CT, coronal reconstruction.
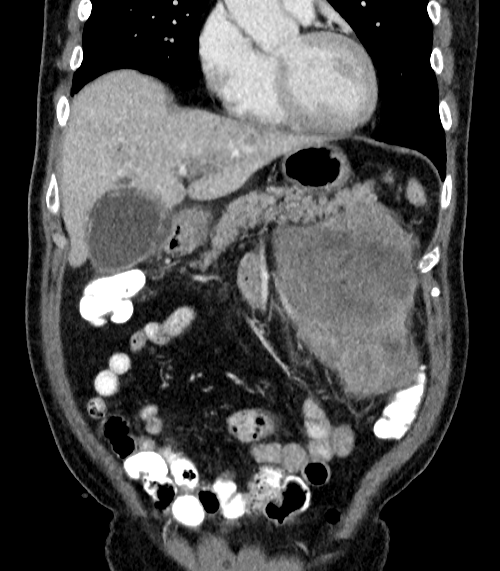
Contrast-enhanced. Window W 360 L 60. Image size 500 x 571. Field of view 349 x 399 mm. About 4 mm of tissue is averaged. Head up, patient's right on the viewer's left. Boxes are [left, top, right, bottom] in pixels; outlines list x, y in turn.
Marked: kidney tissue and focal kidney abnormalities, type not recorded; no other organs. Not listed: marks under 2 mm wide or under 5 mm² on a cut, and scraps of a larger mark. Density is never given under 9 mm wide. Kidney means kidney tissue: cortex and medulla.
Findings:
The right kidney is not seen on this cut. No left kidney tissue is outlined on this cut, only the focal lesion.
- The left kidney has a focal lesion of 143 mm, outline [353, 205, 379, 205, 384, 207, 384, 211, 398, 223, 401, 229, 411, 239, 414, 273, 417, 287, 417, 298, 410, 309, 410, 316, 407, 322, 416, 348, 414, 357, 414, 360, 416, 363, 415, 368, 413, 369, 416, 375, 410, 378, 408, 380, 411, 383, 411, 386, 391, 389, 369, 398, 356, 399, 350, 398, 347, 395, 337, 373, 332, 368, 316, 358, 308, 350, 303, 341, 299, 329, 288, 319, 282, 309, 276, 289, 274, 244, 275, 235, 279, 228, 286, 226, 303, 226, 317, 224, 319, 222, 326, 221, 336, 215, 350, 211, 352, 209, 349, 206]; about 55 HU inside.